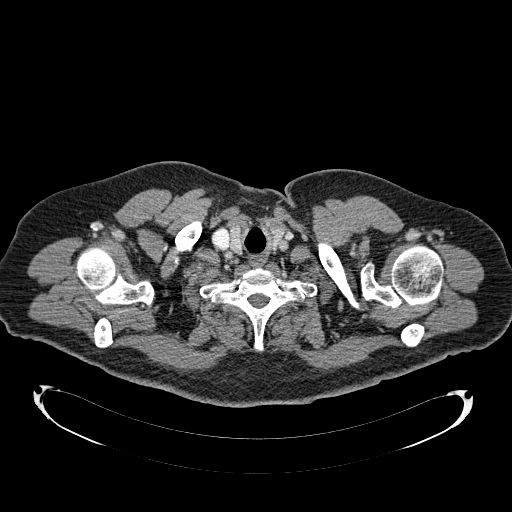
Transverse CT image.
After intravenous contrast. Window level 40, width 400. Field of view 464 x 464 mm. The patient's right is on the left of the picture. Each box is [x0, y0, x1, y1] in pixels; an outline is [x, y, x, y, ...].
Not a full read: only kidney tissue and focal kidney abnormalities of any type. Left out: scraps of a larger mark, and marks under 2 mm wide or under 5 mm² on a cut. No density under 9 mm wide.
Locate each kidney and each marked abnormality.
The slice lies above the level of the kidneys, by about 29 cm; no kidney tissue is cut.